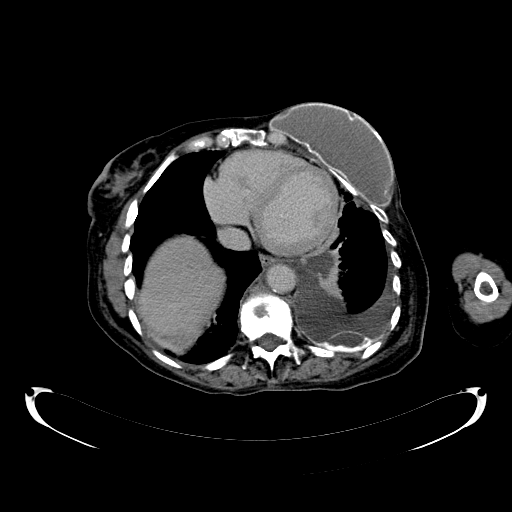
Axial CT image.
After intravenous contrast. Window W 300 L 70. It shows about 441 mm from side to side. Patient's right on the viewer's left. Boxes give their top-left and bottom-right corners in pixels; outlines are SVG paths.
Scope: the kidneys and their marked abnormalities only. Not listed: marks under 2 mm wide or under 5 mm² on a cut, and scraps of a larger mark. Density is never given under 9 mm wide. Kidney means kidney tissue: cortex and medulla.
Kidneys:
This slice is roughly 4 cm above the level of the kidneys and shows no kidney.